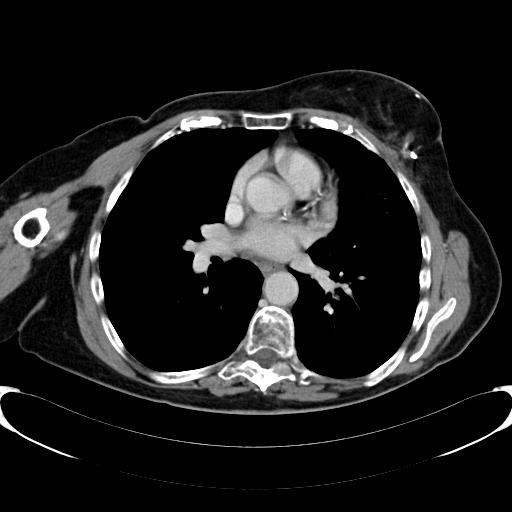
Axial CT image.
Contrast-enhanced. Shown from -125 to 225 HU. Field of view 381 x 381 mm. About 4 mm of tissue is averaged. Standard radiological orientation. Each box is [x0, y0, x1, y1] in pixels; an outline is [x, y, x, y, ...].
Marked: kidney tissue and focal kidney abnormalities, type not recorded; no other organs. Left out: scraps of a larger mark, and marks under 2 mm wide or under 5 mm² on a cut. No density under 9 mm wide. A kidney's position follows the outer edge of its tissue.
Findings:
No kidney is on this slice, which lies about 8 cm above the level of the kidneys.